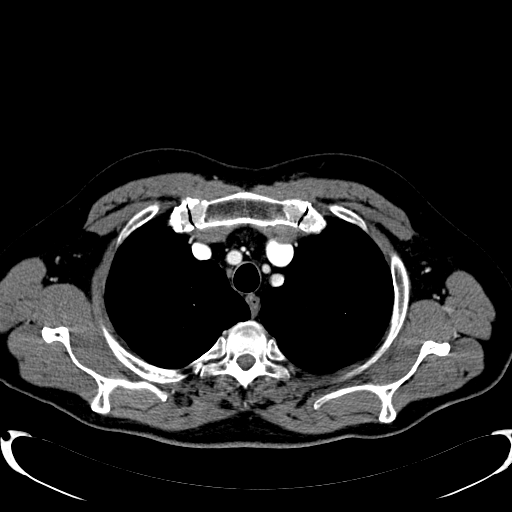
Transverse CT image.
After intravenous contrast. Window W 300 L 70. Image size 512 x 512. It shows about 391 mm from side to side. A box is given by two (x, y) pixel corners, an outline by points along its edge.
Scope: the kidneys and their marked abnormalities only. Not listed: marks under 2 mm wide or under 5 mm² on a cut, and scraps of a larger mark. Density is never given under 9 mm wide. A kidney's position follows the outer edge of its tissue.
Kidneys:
This slice is roughly 27 cm above the level of the kidney and shows no kidney.